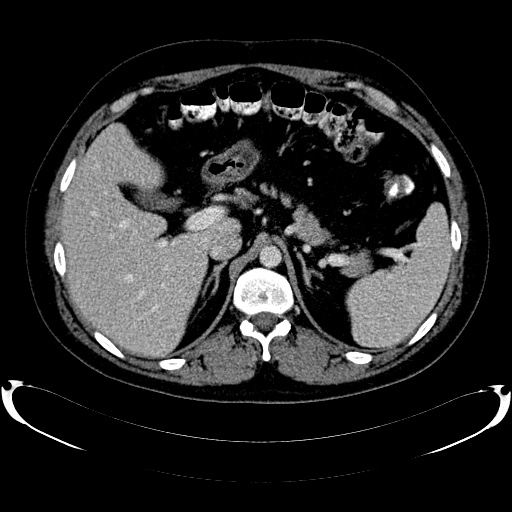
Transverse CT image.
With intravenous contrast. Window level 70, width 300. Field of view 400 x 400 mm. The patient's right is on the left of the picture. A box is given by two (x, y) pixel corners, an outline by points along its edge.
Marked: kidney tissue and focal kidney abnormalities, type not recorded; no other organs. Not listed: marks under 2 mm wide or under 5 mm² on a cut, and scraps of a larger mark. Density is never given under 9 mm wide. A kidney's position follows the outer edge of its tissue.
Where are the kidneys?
The slice lies above the level of the kidneys, by less than 3 cm; no kidney tissue is cut.
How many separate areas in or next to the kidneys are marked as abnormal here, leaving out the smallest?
None.